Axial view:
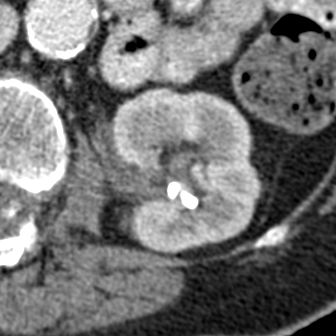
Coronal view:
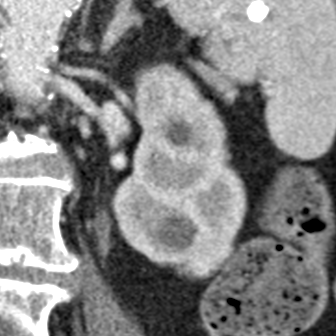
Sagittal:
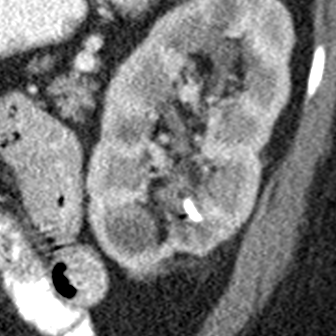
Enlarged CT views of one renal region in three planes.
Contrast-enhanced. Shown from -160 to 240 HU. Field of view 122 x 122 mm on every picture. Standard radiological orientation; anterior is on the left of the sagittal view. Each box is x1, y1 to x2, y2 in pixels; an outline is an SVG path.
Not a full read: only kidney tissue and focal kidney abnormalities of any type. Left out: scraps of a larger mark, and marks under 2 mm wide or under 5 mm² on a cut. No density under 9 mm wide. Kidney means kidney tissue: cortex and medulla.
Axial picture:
The left renal parenchyma is at x1=110 y1=86 x2=262 y2=254.
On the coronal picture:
The left renal parenchyma is at x1=111 y1=64 x2=249 y2=279.
The left kidney has a focal lesion of 17 x 14 mm, lower pole, at x1=152 y1=213 x2=195 y2=257.
11 x 10 mm focal lesion of the left kidney, at x1=164 y1=119 x2=196 y2=148.
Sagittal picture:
Left kidney tissue: outline M190 0H217L215 9L211 14V24L216 27L228 26L241 13L237 0H277L286 9L291 20L294 34L290 58V94L277 116L276 121L271 128L270 135L263 147L261 158L262 171L260 184L257 189V200L242 226L225 242L211 252L187 253L171 250L163 264L156 271L144 276H136L124 270L98 242L90 221L91 197L86 187V177L95 147L101 137V124L105 116L107 91L118 69L144 43L158 22L169 12Z.
- The left kidney has a focal lesion of 22 x 15 mm, anterior lower pole, at x1=104 y1=215 x2=161 y2=259.
- Focal lesion of the left kidney, anterior mid portion, 7 x 7 mm, at x1=115 y1=122 x2=137 y2=145.
- Focal lesion of the left kidney, at x1=208 y1=0 x2=244 y2=30; partly outside the picture.